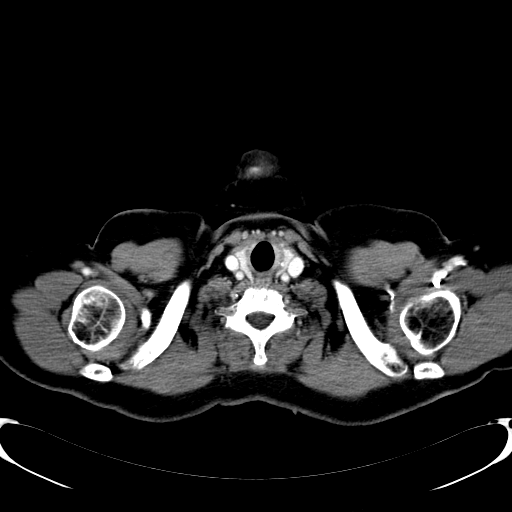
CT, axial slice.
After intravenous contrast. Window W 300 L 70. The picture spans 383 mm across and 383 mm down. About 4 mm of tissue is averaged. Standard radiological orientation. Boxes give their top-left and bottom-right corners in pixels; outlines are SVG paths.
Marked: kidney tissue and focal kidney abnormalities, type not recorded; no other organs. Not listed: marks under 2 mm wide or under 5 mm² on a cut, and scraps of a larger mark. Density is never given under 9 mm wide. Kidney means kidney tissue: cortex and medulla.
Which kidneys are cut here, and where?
The slice lies above the level of the kidneys, by about 28 cm; no kidney tissue is cut.
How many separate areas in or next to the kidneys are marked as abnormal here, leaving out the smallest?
None.